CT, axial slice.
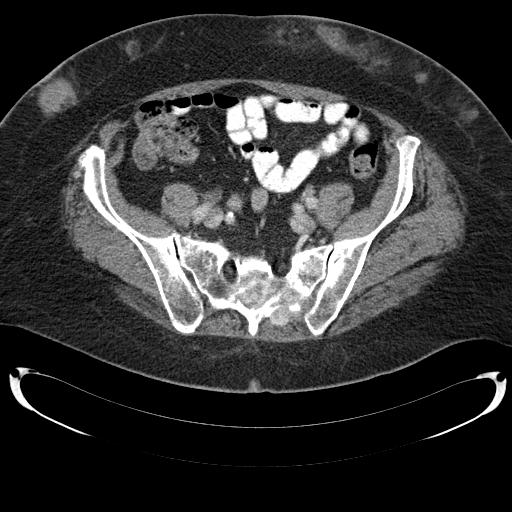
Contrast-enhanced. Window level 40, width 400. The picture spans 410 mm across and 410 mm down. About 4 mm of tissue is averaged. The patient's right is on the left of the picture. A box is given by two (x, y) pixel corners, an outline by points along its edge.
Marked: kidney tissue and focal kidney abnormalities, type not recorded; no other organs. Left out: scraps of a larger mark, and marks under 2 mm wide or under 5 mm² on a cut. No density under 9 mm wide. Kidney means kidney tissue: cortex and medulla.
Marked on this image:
This slice is roughly 6 cm below the level of the kidney and shows no kidney.